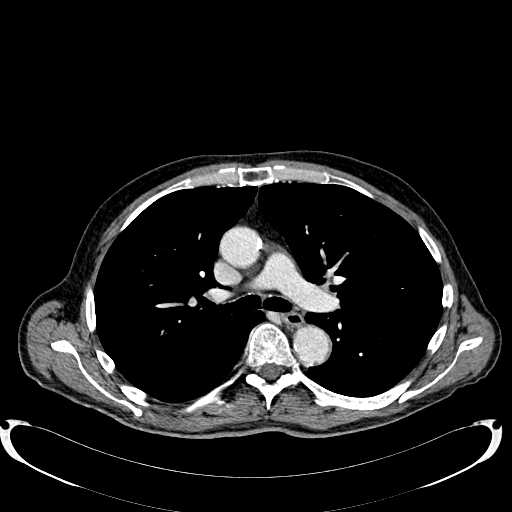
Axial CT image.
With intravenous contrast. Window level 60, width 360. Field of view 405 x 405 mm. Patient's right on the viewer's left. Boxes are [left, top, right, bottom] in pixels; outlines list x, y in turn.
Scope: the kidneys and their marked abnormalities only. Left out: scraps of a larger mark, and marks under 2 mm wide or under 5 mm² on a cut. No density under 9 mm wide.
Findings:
This slice is roughly 18 cm above the level of the kidney and shows no kidney.